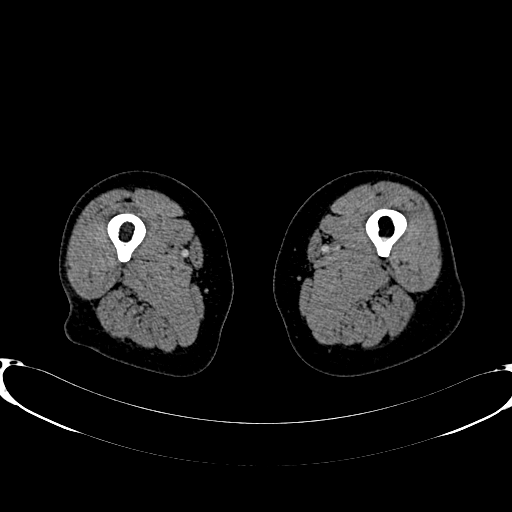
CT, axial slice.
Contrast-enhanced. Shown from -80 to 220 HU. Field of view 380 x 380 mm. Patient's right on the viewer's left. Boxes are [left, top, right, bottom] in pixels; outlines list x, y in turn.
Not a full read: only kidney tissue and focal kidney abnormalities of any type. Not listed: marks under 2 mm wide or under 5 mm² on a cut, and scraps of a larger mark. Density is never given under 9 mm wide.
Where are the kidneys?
This slice is about 35 cm below the level of the kidneys and shows no kidney.
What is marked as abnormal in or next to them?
None.